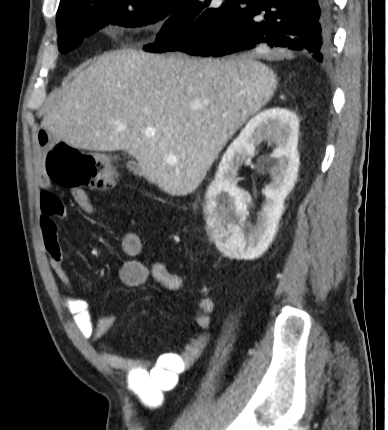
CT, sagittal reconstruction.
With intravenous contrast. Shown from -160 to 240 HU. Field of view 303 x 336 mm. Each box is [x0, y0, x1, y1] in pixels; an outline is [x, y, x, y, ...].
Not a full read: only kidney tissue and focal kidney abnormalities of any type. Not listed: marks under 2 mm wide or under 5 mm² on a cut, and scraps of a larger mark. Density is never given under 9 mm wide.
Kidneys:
Right kidney [203, 105, 302, 262].
| Finding | Site and notes | Size | Density | Location |
|---|---|---|---|---|
| abnormality, right kidney | anterior lower third | 30 x 18 mm | about 45 HU inside, lower than the kidney tissue beside it (about 135 HU) | [214, 190, 241, 228] |